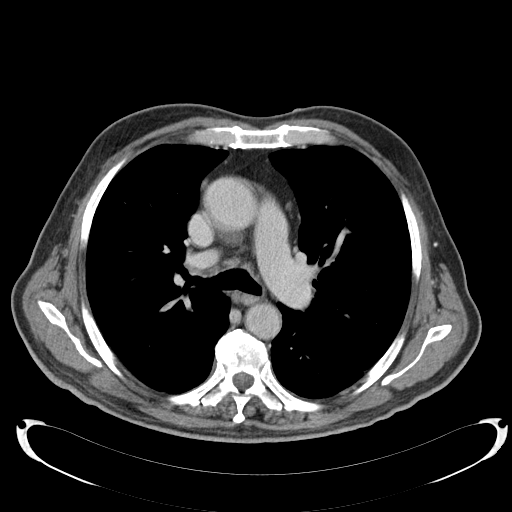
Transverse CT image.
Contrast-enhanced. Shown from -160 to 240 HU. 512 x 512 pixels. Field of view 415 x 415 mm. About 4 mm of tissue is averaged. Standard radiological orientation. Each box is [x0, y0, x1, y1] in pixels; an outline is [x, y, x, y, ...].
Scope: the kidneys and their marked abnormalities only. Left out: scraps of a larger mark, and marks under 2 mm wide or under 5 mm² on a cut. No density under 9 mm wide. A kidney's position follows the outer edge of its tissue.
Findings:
The slice lies above the level of the kidneys, by about 20 cm; no kidney tissue is cut.